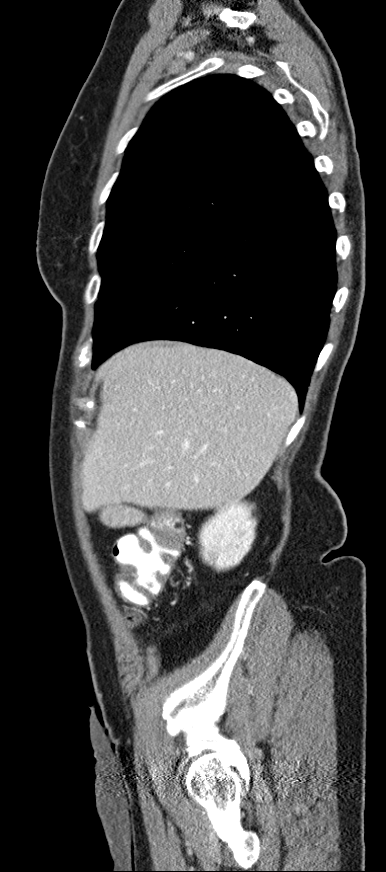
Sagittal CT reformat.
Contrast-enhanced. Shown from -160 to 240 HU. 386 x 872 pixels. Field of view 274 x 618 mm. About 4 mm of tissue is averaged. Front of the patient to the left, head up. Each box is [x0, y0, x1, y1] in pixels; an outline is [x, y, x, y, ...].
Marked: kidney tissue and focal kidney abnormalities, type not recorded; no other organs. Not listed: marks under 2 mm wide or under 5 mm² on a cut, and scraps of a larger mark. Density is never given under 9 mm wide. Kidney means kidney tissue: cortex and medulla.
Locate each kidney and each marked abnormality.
Right kidney [198, 498, 257, 571].
The right kidney shows no marked focal lesion here.